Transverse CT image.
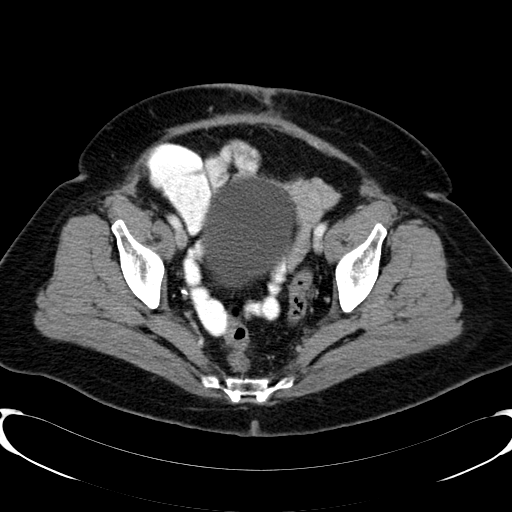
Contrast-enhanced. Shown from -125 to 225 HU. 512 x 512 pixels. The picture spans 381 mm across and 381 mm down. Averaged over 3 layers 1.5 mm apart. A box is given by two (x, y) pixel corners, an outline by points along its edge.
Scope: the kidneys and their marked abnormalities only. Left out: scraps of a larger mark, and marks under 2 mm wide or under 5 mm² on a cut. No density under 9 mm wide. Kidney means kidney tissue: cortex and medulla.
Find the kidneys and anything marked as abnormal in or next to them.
No kidney is on this slice, which lies about 12 cm below the level of the kidneys.